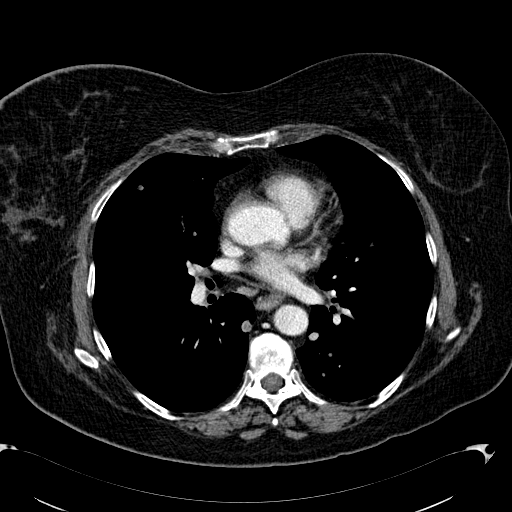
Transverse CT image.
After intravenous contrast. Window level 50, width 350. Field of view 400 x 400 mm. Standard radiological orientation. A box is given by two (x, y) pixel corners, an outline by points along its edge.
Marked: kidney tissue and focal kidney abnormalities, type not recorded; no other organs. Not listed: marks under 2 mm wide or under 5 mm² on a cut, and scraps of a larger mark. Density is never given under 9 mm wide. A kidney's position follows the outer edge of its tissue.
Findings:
No kidney is on this slice, which lies roughly 10 cm above the level of the kidneys.